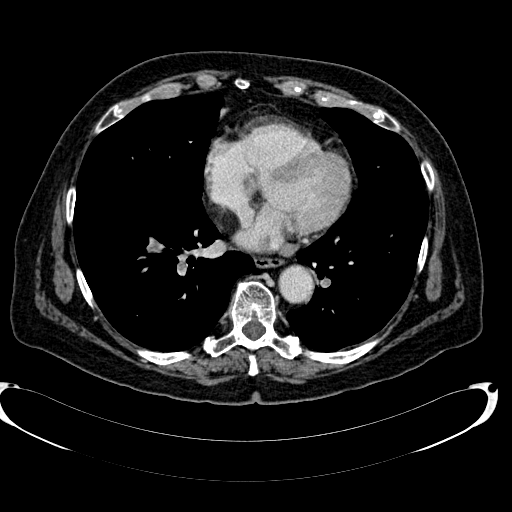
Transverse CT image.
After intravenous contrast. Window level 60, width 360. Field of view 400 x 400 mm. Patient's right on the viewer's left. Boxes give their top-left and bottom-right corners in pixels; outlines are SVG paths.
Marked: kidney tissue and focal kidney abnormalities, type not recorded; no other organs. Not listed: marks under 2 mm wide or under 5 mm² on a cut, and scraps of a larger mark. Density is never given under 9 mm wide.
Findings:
The slice lies above the level of the kidneys, by roughly 10 cm; no kidney tissue is cut.